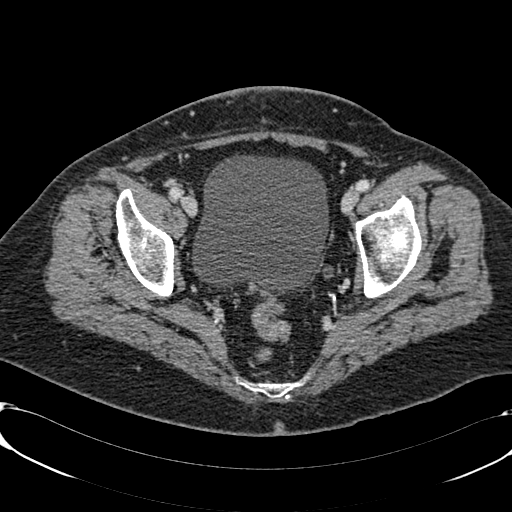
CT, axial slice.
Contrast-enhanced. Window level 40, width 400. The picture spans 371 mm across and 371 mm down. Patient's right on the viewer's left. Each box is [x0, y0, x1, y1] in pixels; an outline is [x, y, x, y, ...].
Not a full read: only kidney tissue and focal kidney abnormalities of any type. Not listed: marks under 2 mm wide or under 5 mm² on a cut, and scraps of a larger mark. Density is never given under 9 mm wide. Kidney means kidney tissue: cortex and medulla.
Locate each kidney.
This slice is about 13 cm below the level of the kidneys and shows no kidney.
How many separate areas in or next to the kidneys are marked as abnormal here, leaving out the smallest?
None.